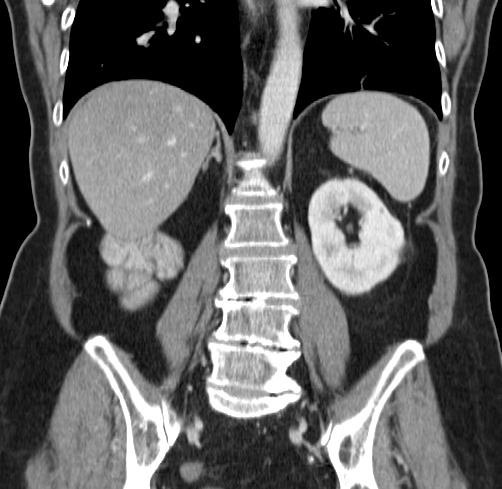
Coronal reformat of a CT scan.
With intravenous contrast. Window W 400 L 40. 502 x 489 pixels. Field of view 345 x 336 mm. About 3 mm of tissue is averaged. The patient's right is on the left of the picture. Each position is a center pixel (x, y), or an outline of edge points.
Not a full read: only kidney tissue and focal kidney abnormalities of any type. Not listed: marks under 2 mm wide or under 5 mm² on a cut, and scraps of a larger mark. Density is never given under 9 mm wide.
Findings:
There is no right kidney. Left kidney tissue: outline (332, 179) (354, 179) (356, 181) (362, 181) (365, 183) (374, 190) (384, 206) (393, 214) (401, 224) (404, 231) (404, 243) (399, 252) (399, 260) (396, 268) (391, 275) (381, 283) (364, 293) (351, 293) (338, 288) (330, 280) (324, 269) (317, 261) (312, 248) (312, 233) (308, 222) (309, 204) (315, 192) (326, 181).
Lesion of the left kidney, at center (381, 210); under 5 mm on this cut.
Left renal lesion, at center (401, 254); only its edge is cut here.